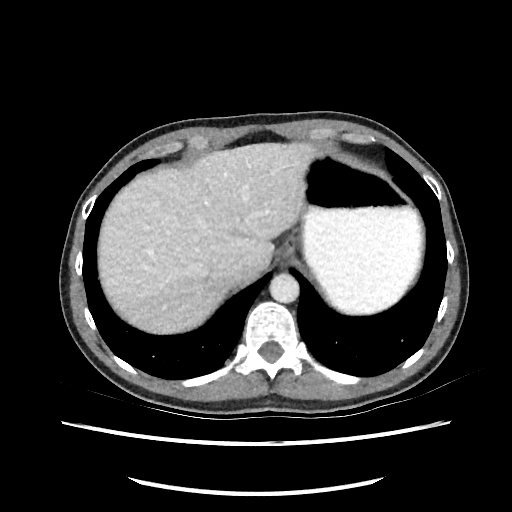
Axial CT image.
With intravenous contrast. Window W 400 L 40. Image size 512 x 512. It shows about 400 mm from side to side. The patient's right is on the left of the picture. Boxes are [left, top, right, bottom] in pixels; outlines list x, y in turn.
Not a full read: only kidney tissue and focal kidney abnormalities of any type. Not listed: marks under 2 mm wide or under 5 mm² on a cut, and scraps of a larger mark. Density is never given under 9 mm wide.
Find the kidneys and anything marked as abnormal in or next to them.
This slice is about 4 cm above the level of the kidneys and shows no kidney.